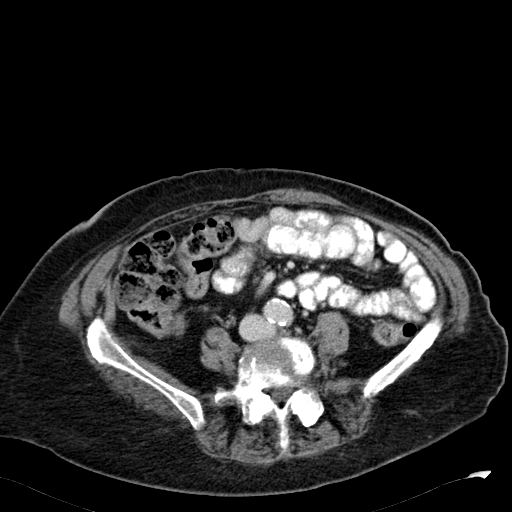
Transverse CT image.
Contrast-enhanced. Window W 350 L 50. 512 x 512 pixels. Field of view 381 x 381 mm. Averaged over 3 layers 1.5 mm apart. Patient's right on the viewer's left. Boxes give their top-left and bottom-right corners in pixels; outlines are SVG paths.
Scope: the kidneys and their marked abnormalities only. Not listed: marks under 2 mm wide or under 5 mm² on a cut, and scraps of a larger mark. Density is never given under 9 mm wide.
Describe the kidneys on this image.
This slice is less than 3 cm below the level of the kidneys and shows no kidney.